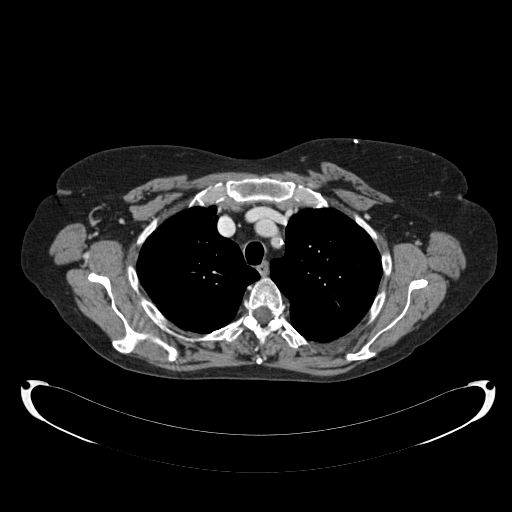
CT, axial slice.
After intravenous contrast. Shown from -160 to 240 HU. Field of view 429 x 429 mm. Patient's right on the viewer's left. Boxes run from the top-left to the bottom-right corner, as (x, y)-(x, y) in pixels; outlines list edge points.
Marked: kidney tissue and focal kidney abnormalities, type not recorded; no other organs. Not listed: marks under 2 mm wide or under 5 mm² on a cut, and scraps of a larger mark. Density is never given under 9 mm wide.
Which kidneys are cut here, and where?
No kidney is on this slice, which lies roughly 19 cm above the level of the kidney.
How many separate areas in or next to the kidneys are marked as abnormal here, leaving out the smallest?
None.